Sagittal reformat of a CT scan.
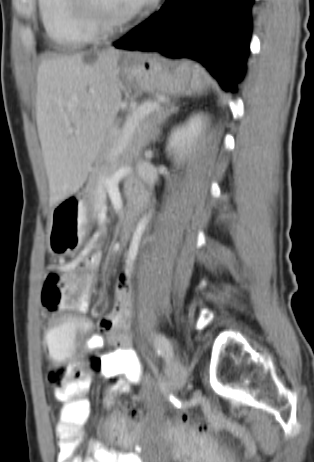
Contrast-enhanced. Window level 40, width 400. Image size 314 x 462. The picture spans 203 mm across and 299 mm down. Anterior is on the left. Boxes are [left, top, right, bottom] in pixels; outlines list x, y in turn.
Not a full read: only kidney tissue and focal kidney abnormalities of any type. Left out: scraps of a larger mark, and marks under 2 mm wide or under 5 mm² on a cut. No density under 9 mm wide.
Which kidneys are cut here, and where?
The left renal parenchyma is at [165, 112, 211, 160].
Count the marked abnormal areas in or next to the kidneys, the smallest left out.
None.
The left kidney shows no marked focal abnormality here.